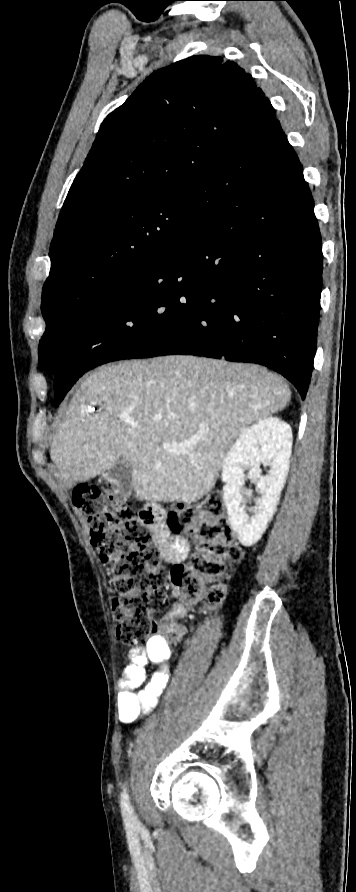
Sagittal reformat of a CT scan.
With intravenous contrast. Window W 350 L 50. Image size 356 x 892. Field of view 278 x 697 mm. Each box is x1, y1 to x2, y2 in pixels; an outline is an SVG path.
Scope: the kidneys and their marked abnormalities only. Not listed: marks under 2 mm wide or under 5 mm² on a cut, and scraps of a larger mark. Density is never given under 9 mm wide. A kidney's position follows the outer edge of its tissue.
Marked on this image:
The right renal parenchyma is at x1=221 y1=417 x2=295 y2=549.
No focal abnormality is marked in the right kidney on this image.